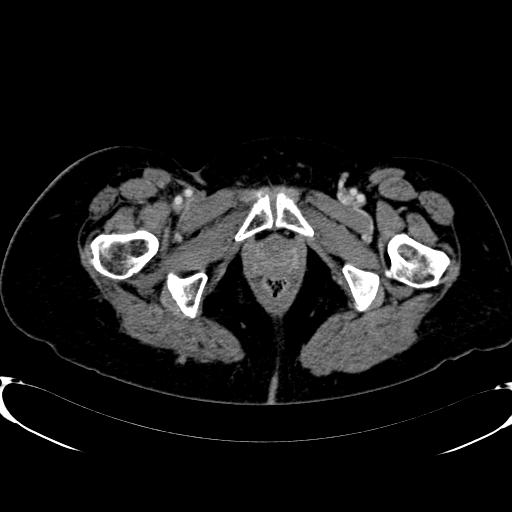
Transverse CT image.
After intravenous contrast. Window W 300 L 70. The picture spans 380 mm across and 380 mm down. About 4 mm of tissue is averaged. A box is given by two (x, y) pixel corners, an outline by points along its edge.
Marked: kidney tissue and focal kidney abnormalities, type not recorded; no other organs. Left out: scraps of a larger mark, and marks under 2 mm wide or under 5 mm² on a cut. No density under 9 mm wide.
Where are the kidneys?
No kidney is on this slice, which lies roughly 19 cm below the level of the kidneys.
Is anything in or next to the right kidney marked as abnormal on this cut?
No.
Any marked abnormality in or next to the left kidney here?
No.